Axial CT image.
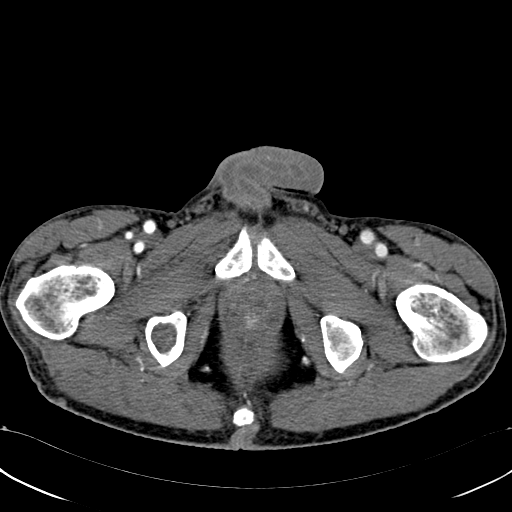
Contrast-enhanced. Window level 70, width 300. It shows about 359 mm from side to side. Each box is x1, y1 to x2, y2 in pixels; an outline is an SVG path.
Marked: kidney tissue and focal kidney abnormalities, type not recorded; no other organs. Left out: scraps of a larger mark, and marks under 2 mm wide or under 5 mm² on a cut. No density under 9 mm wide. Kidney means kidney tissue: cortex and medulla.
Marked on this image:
The slice lies below the level of the kidney, by about 19 cm; no kidney tissue is cut.